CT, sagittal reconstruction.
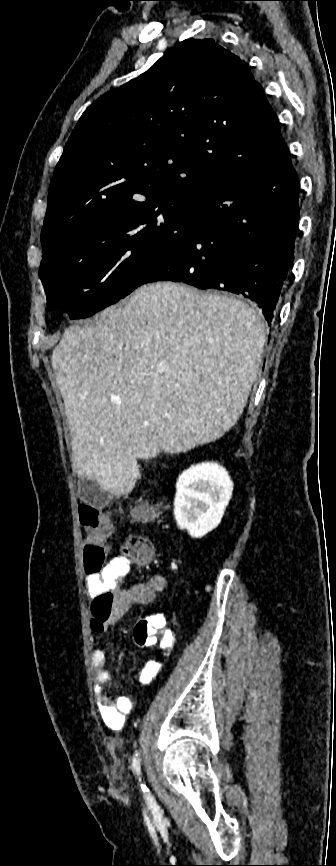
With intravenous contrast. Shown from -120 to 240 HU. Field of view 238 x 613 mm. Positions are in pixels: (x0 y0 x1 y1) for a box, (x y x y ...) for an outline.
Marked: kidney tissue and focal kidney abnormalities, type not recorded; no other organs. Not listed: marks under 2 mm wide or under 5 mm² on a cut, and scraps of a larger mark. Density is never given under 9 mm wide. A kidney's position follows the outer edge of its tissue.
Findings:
Right kidney (172 460 234 539).
No focal abnormality is marked in the right kidney on this image.